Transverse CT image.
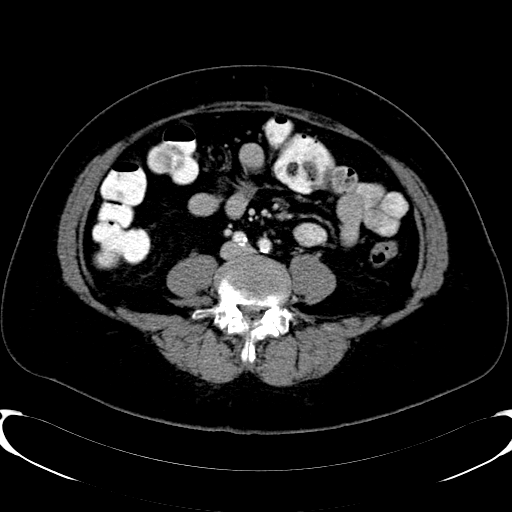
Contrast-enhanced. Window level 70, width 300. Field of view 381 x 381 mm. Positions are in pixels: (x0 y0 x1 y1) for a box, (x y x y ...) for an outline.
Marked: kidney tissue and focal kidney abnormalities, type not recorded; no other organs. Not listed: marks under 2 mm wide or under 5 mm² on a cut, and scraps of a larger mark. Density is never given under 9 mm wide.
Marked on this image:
No kidney is on this slice, which lies less than 3 cm below the level of the kidneys.